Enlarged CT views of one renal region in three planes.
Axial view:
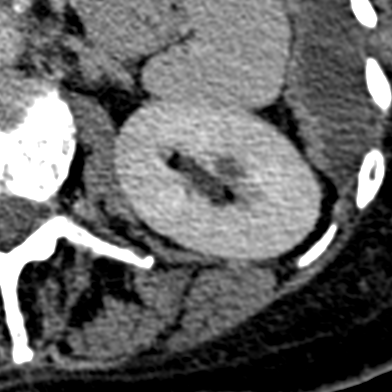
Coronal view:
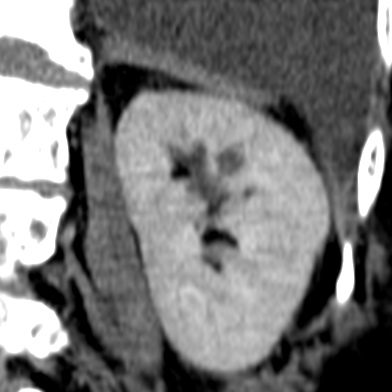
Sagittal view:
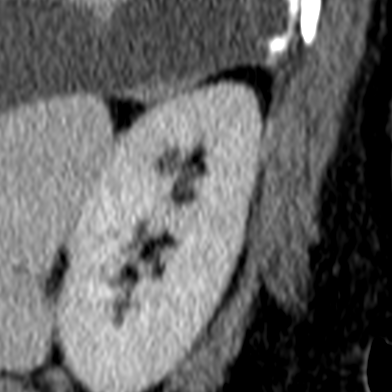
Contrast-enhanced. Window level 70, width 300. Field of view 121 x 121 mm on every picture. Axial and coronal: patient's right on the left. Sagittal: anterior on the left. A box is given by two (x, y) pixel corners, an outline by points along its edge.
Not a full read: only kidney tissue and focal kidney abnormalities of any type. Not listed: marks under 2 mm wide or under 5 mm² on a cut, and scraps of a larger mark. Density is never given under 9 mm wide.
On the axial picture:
The left renal parenchyma is at (111, 95)-(327, 264), at the level of its upper pole.
- Focal abnormality of the left kidney, 12 x 9 mm, outline (218, 154) (232, 154) (234, 155) (245, 166) (245, 179) (243, 179) (239, 182) (221, 182) (215, 176) (215, 168) (212, 164) (212, 161) (215, 158) (215, 155).
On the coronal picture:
Left kidney (111, 85)-(333, 374).
Focal abnormality of the left kidney, at (144, 84)-(163, 96); smaller than 5 mm in this plane.
Focal abnormality of the left kidney, 10 x 8 mm, outline (231, 147) (239, 148) (245, 158) (245, 163) (236, 175) (234, 176) (223, 176) (219, 173) (215, 159) (221, 151).
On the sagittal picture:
Left kidney tissue: (53, 76)-(265, 391).
- Focal abnormality of the left kidney, 10 x 9 mm, outline (170, 147) (176, 147) (180, 150) (182, 153) (183, 163) (184, 165) (180, 167) (173, 176) (170, 177) (160, 176) (154, 170) (153, 167) (154, 159) (167, 148).
The focal abnormality at (210, 152)-(247, 184) (axial), (213, 145)-(247, 178) (coronal) and (151, 145)-(186, 179) (sagittal) is one and the same: left kidney, at the junction of the mid portion and upper pole, 10 x 10 x 9 mm (transverse x AP x craniocaudal).